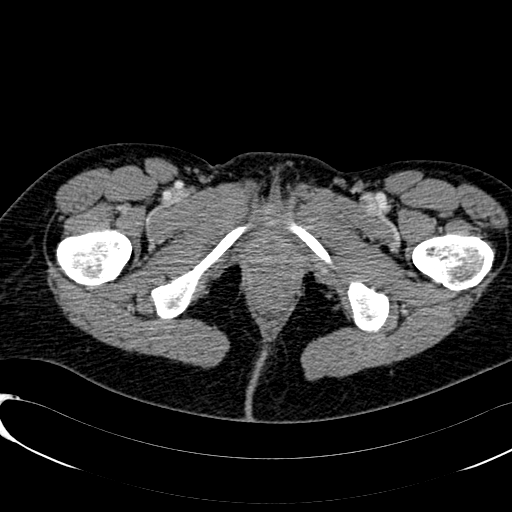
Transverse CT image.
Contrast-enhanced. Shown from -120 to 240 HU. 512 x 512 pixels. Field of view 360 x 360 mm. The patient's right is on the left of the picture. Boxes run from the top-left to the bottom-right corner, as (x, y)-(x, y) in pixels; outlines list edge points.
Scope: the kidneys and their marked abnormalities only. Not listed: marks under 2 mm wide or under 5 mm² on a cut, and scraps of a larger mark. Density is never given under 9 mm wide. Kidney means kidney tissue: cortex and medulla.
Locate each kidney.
The slice lies below the level of the kidneys, by about 20 cm; no kidney tissue is cut.
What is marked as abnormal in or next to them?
None.